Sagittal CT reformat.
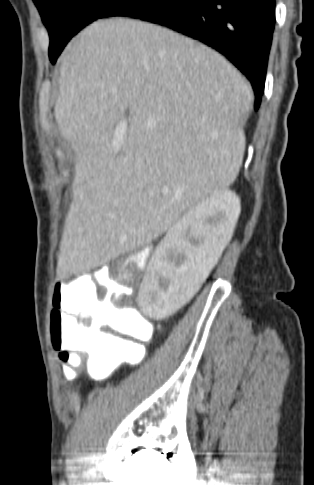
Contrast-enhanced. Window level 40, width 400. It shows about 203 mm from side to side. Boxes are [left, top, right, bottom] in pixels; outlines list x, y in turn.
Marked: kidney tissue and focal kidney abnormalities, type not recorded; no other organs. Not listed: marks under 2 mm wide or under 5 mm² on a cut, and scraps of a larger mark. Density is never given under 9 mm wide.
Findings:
Right kidney tissue: outline [222, 188, 236, 193, 241, 200, 241, 210, 239, 213, 238, 220, 236, 222, 236, 229, 231, 236, 230, 243, 227, 245, 221, 257, 211, 269, 211, 271, 208, 273, 208, 275, 199, 286, 194, 295, 182, 308, 178, 309, 176, 313, 165, 320, 154, 320, 150, 318, 143, 312, 142, 308, 137, 301, 137, 295, 139, 293, 139, 285, 142, 279, 143, 272, 146, 270, 145, 266, 152, 256, 152, 251, 155, 249, 156, 244, 163, 237, 163, 235, 176, 221, 180, 219, 180, 217, 183, 214, 189, 211, 205, 197, 207, 197, 210, 193, 215, 190, 220, 190].